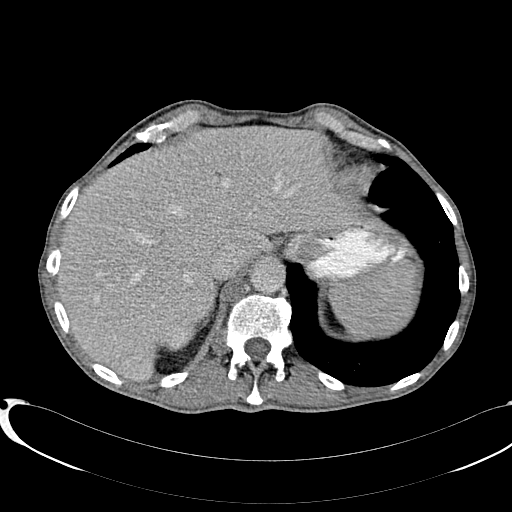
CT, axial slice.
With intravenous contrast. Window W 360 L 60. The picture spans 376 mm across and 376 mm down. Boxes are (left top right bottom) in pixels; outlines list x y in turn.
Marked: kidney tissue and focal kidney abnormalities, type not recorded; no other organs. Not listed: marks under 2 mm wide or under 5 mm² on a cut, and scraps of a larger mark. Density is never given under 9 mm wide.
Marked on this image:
Right kidney (163 323 195 349). The left kidney is not seen on this cut.
No focal lesion is recorded in the right kidney on this cut.